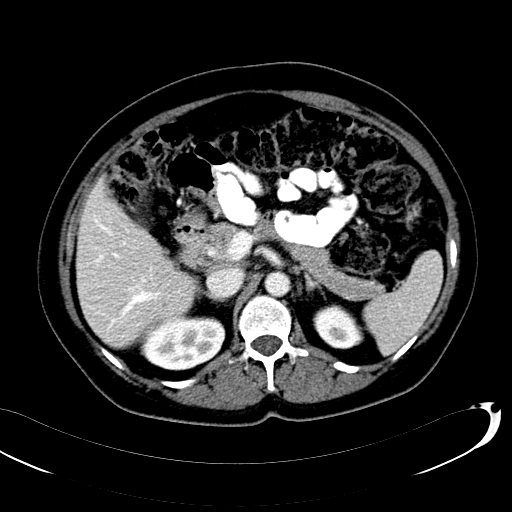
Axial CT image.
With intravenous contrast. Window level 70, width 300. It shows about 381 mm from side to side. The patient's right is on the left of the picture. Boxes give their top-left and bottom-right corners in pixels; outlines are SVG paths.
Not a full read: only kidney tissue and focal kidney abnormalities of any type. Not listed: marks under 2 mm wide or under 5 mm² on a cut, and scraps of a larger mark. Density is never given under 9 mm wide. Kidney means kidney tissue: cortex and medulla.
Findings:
Right kidney x1=140 y1=316 x2=227 y2=372, at the level of its upper pole. The left renal parenchyma is at x1=312 y1=304 x2=365 y2=351, at the level of its upper pole.
No focal abnormality is recorded in either kidney on this cut.